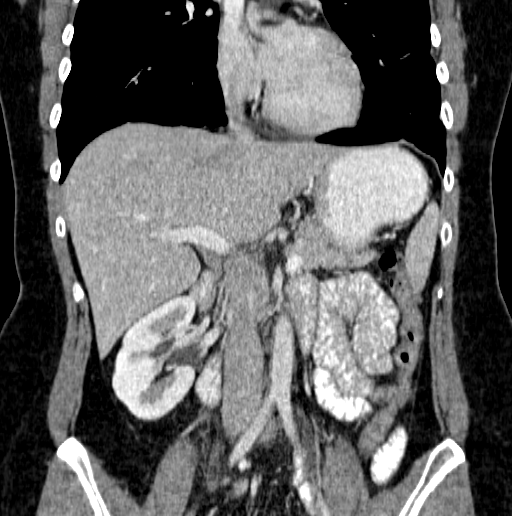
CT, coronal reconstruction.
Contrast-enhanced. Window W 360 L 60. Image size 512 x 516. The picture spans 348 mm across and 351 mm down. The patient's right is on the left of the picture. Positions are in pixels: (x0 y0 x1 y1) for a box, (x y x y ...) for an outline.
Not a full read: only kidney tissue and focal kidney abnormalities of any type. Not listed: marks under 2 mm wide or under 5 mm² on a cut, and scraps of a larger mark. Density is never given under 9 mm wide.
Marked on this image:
The right renal parenchyma is at (111 294 198 421). No left kidney on this image.
No focal abnormality is marked in the right kidney on this image.